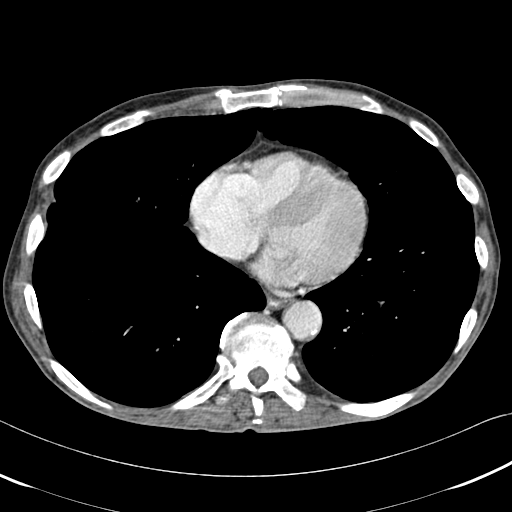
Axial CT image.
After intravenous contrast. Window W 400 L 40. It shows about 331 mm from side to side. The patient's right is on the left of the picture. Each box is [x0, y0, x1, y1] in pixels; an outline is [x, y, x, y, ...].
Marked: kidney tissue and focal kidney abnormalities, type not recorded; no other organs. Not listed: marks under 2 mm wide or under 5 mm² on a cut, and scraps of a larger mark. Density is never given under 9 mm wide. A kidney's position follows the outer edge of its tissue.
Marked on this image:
The slice lies above the level of the kidneys, by roughly 6 cm; no kidney tissue is cut.